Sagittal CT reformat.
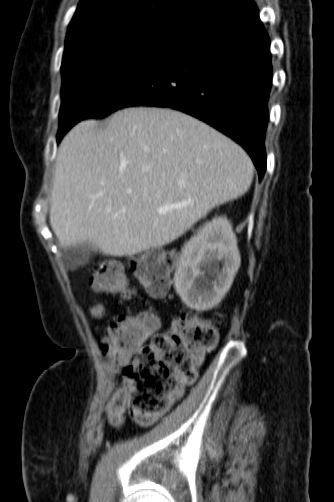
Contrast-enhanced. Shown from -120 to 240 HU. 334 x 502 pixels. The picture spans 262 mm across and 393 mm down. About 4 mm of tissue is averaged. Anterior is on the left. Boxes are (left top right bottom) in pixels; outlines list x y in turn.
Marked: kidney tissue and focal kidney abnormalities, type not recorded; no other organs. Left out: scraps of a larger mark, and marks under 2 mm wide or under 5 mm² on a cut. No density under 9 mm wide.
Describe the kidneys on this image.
Right kidney tissue: (172 216 243 314).
The right kidney shows no marked focal abnormality here.